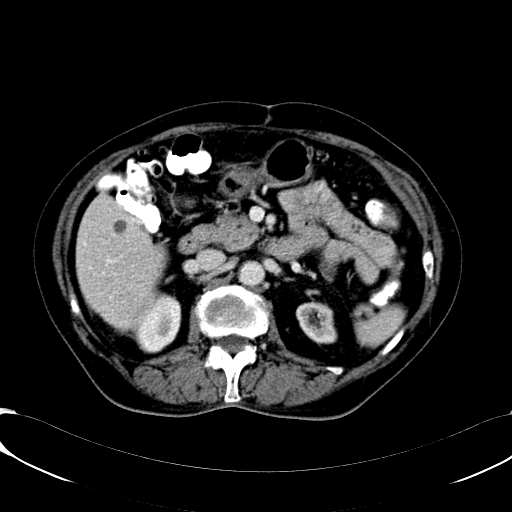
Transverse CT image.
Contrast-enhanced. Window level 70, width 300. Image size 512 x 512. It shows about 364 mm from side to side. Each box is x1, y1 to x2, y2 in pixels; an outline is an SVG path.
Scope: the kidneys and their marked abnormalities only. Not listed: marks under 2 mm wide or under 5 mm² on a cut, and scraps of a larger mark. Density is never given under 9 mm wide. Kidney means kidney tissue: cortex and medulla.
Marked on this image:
Right kidney tissue: x1=136 y1=297 x2=183 y2=354, cut through its upper third. Left kidney tissue: x1=294 y1=300 x2=338 y2=345, cut through its upper third.
No focal abnormality is recorded in either kidney on this cut.